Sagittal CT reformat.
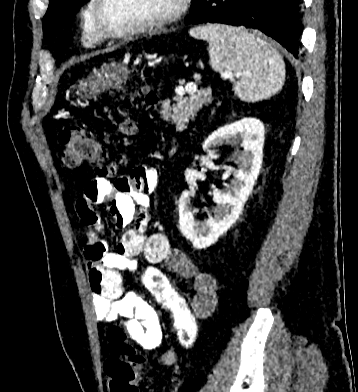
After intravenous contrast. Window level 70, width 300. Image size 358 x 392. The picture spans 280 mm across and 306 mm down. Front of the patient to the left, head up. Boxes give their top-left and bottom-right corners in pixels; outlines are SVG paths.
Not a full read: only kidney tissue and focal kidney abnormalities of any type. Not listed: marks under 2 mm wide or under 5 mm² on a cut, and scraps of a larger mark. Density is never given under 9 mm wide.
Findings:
Left kidney x1=175 y1=115 x2=267 y2=251.
No focal abnormality is marked in the left kidney on this image.